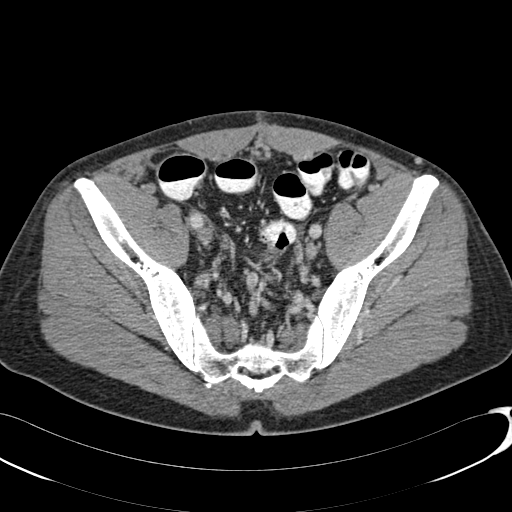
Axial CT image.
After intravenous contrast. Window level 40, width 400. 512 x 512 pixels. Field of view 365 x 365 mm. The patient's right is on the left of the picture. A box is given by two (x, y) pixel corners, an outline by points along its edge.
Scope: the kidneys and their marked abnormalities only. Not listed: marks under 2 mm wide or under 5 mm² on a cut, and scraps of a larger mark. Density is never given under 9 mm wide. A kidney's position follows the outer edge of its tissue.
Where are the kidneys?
No kidney is on this slice, which lies roughly 13 cm below the level of the kidneys.
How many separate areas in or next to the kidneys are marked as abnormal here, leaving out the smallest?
None.